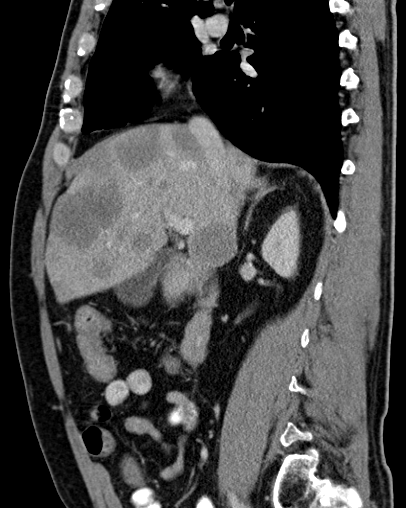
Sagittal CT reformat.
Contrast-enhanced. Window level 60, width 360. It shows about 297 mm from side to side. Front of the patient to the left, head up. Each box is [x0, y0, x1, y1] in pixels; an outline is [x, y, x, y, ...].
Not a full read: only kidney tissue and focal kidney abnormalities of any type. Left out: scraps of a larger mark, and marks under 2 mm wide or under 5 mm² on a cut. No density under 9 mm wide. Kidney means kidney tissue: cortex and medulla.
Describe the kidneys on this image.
Right kidney tissue: [259, 208, 302, 280].
No lesion is recorded in the right kidney on this cut.